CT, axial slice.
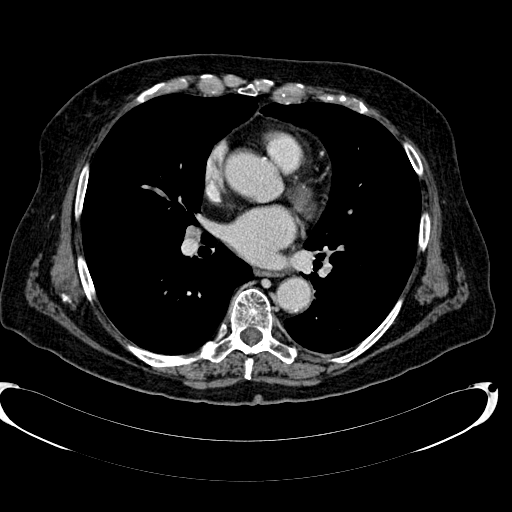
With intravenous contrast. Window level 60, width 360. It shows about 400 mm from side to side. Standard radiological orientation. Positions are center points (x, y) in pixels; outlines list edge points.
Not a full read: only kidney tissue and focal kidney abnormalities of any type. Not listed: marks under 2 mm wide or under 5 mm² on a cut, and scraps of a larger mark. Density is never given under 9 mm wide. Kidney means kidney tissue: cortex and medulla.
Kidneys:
This slice is about 13 cm above the level of the kidneys and shows no kidney.